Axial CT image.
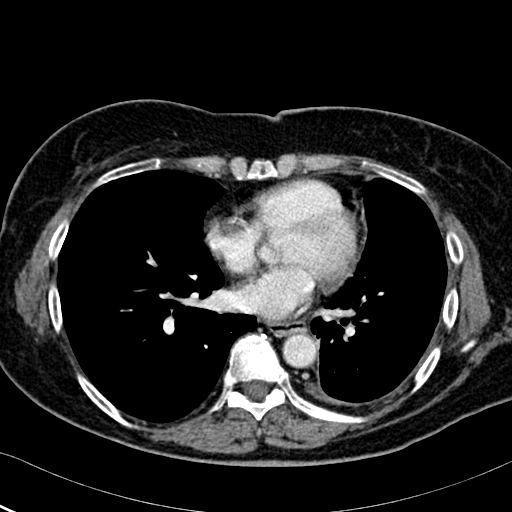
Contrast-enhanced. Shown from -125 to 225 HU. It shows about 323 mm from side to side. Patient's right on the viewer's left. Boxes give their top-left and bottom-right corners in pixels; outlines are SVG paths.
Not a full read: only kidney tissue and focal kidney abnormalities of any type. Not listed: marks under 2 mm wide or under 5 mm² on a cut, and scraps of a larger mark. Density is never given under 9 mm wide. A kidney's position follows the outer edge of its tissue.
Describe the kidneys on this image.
The slice lies above the level of the kidneys, by about 11 cm; no kidney tissue is cut.